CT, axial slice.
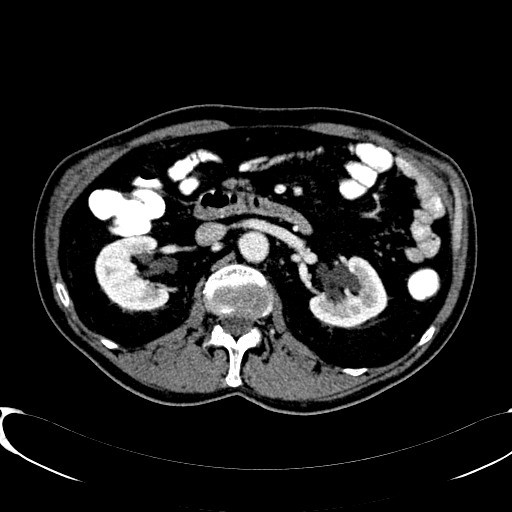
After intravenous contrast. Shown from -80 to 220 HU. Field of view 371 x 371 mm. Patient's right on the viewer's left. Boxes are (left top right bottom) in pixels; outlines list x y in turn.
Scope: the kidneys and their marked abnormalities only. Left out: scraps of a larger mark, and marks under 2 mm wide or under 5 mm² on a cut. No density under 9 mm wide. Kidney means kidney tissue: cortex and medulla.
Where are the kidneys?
Right kidney tissue: (93 234 170 313), cut through its mid portion. Left kidney (308 255 389 329); the slice crosses its mid portion.
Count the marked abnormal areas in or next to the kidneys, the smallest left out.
None.
No focal abnormality is recorded in either kidney on this cut.